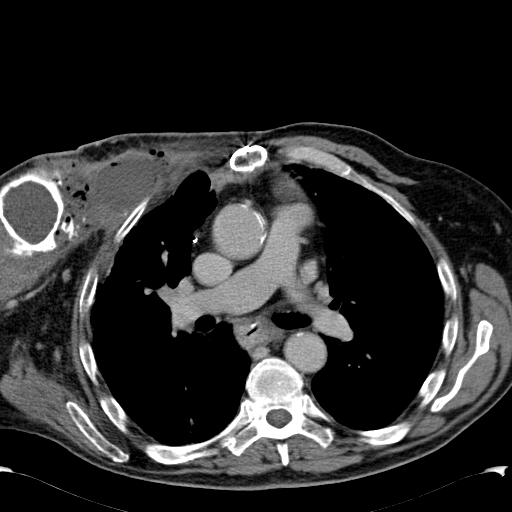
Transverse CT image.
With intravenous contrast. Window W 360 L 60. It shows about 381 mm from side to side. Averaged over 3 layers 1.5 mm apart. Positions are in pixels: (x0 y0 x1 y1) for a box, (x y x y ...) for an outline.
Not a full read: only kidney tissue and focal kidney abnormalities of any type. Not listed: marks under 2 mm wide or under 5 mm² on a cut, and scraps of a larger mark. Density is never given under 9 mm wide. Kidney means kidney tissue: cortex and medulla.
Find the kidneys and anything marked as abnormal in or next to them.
The slice lies above the level of the kidneys, by roughly 15 cm; no kidney tissue is cut.